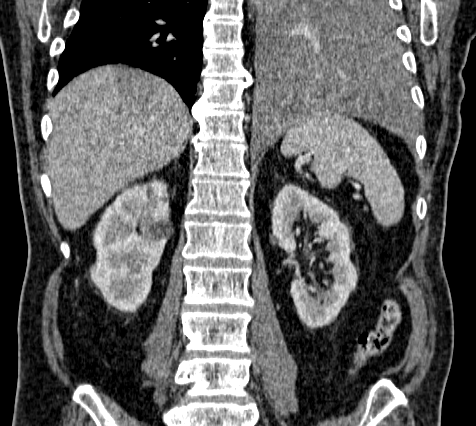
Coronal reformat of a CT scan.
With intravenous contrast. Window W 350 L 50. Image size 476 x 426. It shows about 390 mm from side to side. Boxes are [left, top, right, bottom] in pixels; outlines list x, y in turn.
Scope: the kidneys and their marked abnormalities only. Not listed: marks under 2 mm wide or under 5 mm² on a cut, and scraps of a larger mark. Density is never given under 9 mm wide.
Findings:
Right kidney tissue: outline [153, 179, 162, 181, 165, 183, 167, 187, 169, 207, 168, 218, 171, 220, 171, 223, 166, 220, 158, 220, 147, 231, 153, 236, 154, 239, 167, 240, 165, 243, 163, 252, 160, 256, 158, 265, 152, 272, 151, 288, 149, 290, 146, 300, 133, 313, 124, 313, 119, 309, 114, 309, 109, 304, 93, 279, 92, 269, 93, 266, 96, 264, 97, 260, 97, 250, 95, 247, 96, 229, 103, 217, 103, 214, 107, 211, 110, 205, 122, 192, 134, 186, 137, 183, 149, 183]. Left kidney tissue: [271, 181, 360, 331].
- 2.2 x 1.7 cm abnormality of the right kidney, medial part, outline [158, 219, 166, 219, 173, 225, 173, 230, 174, 231, 168, 238, 164, 240, 152, 239, 153, 237, 147, 232, 149, 227]; about 5 HU inside, lower than the kidney tissue beside it (about 90 HU).
- 0.7 x 0.5 cm abnormality of the right kidney, upper pole, at [146, 186, 154, 197].
- 0.9 x 0.7 cm abnormality of the left kidney, medial part, at [269, 235, 280, 246].
- Abnormality of the left kidney, at [330, 316, 336, 322]; seen only at its margin on this cut.